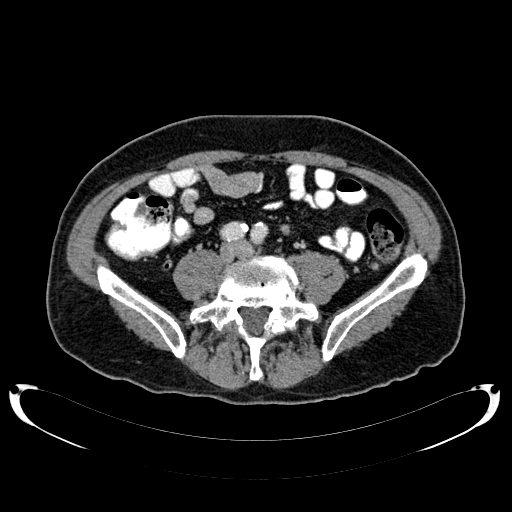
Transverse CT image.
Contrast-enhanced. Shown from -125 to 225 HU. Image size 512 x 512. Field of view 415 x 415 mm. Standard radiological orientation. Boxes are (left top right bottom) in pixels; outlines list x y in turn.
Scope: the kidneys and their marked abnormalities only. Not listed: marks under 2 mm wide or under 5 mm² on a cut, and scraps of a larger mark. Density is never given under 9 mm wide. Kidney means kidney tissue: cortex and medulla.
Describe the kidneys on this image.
This slice is roughly 5 cm below the level of the kidneys and shows no kidney.